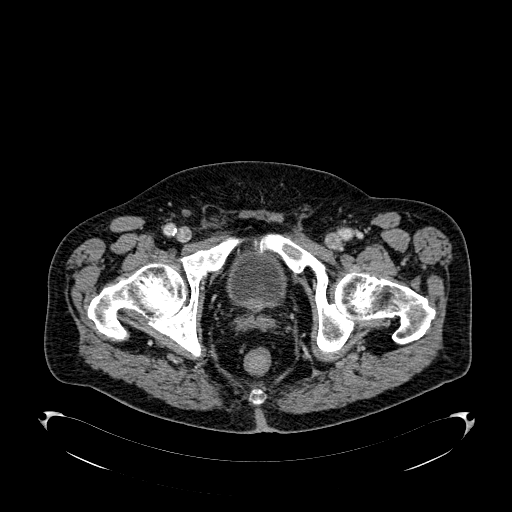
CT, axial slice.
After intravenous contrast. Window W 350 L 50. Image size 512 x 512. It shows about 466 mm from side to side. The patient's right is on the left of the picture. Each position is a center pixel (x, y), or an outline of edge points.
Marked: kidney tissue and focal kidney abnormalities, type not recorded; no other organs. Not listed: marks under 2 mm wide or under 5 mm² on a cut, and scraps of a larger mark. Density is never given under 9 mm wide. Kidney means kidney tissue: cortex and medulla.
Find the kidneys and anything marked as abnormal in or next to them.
The slice lies below the level of the kidneys, by roughly 22 cm; no kidney tissue is cut.